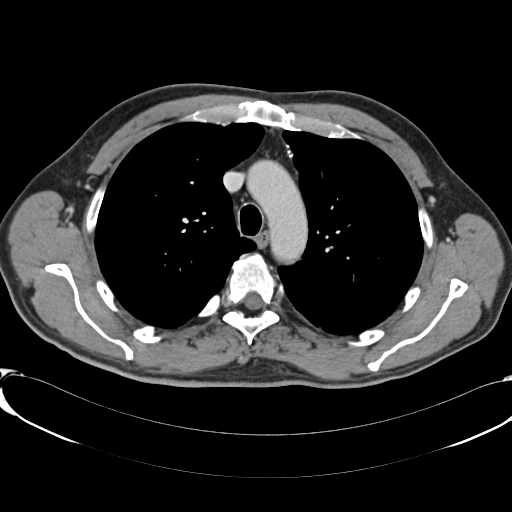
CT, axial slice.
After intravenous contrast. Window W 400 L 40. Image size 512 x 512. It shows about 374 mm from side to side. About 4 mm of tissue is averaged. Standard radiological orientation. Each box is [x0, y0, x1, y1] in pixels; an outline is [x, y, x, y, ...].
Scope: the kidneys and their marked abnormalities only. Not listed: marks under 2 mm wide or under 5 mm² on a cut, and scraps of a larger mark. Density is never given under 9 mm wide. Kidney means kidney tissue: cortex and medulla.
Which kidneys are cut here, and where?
No kidney is on this slice, which lies about 18 cm above the level of the kidneys.
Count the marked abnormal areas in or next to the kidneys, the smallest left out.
None.